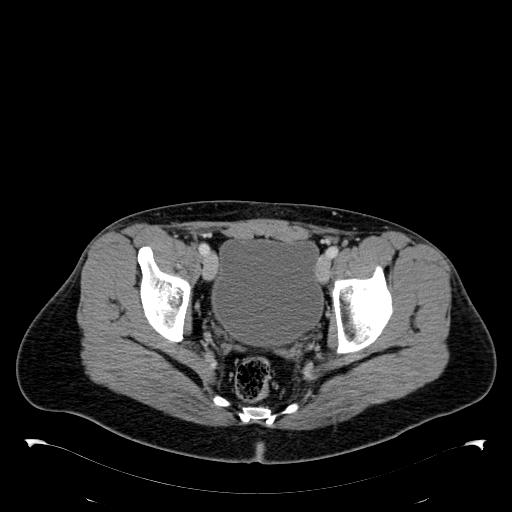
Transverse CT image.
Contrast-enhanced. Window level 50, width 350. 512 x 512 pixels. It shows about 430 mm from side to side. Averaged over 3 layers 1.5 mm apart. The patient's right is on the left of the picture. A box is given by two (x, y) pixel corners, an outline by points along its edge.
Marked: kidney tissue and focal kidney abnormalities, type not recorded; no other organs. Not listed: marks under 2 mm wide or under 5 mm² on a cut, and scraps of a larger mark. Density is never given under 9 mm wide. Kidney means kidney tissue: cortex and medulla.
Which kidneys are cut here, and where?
The slice lies below the level of the kidneys, by about 18 cm; no kidney tissue is cut.
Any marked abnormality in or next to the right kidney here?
No.
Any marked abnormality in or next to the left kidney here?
No.